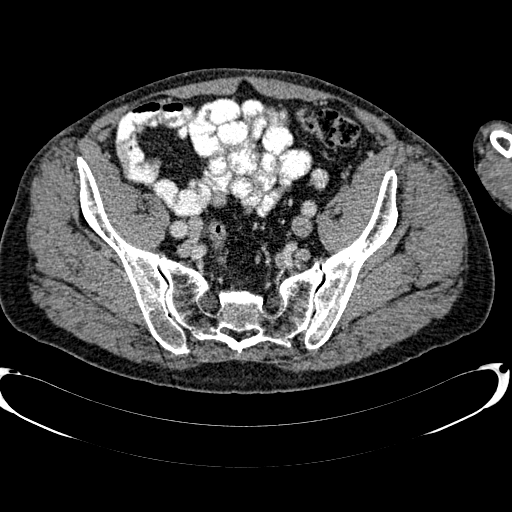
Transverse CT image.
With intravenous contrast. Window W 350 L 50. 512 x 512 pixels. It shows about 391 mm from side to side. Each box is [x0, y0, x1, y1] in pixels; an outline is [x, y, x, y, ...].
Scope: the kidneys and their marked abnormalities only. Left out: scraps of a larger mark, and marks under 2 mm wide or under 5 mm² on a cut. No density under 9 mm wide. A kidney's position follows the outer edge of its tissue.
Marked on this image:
No kidney is on this slice, which lies roughly 10 cm below the level of the kidneys.